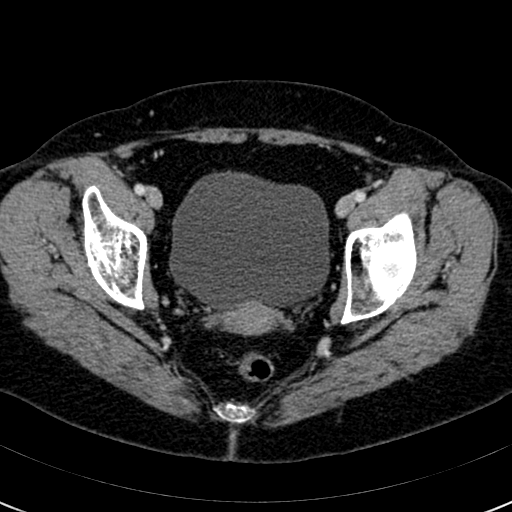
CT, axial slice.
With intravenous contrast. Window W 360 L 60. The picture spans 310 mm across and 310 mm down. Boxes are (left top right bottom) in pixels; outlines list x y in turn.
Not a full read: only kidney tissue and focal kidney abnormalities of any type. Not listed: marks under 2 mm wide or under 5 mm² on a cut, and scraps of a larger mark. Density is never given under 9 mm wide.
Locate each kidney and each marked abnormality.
No kidney is on this slice, which lies roughly 18 cm below the level of the kidneys.